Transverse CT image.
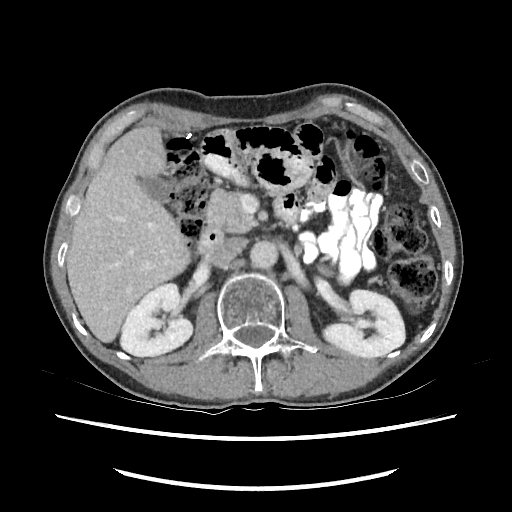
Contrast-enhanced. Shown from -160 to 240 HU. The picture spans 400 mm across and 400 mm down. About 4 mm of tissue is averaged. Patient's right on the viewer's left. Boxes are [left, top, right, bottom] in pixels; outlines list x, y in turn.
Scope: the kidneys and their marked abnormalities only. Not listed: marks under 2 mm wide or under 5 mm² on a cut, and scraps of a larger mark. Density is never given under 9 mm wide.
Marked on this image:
Right kidney tissue: outline [166, 284, 173, 284, 177, 287, 178, 299, 175, 306, 170, 309, 166, 309, 162, 303, 160, 308, 156, 310, 152, 315, 155, 320, 158, 322, 158, 330, 162, 333, 167, 332, 172, 326, 172, 322, 180, 318, 188, 320, 192, 324, 192, 333, 185, 342, 167, 353, 151, 357, 135, 357, 127, 350, 125, 350, 122, 346, 122, 332, 125, 327, 126, 321, 134, 311, 135, 307, 141, 302, 145, 296, 157, 289, 162, 288], at the level of its interpolar region. Left kidney tissue: outline [358, 289, 382, 295, 383, 297, 394, 302, 398, 308, 405, 325, 406, 339, 398, 348, 396, 348, 392, 352, 377, 358, 366, 358, 358, 355, 351, 355, 341, 348, 333, 345, 324, 338, 324, 330, 327, 327, 339, 324, 347, 324, 352, 327, 355, 327, 360, 332, 361, 339, 363, 341, 376, 333, 377, 319, 375, 313, 371, 310, 369, 310, 362, 314, 357, 314, 353, 310, 351, 305, 351, 293, 353, 292, 352, 290]; the slice crosses its interpolar region.
No focal abnormality is marked in either kidney on this image.